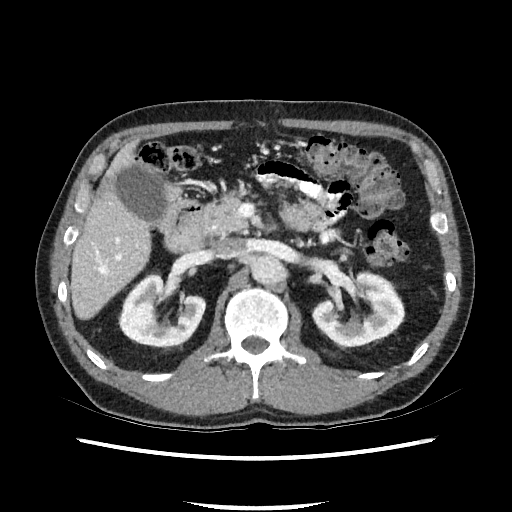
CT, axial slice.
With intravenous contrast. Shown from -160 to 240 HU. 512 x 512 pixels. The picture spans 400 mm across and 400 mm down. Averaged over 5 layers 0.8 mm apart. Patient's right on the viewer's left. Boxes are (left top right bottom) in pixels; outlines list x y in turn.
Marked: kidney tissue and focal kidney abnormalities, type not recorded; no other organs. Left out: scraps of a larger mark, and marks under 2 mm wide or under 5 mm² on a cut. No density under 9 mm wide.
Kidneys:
The right renal parenchyma is at (118 273 208 349). Left kidney tissue: (310 271 406 349).
The left kidney shows no marked focal abnormality here.